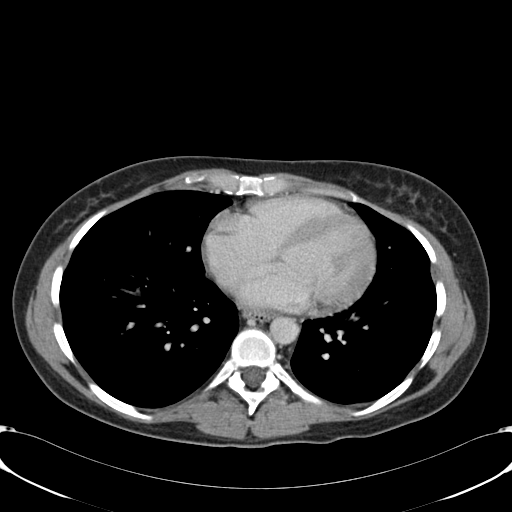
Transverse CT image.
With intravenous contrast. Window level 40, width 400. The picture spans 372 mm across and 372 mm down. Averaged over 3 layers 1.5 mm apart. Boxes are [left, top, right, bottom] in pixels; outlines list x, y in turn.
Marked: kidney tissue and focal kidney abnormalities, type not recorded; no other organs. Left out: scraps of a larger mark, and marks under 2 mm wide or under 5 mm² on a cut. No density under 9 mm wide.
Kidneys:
This slice is about 6 cm above the level of the kidneys and shows no kidney.